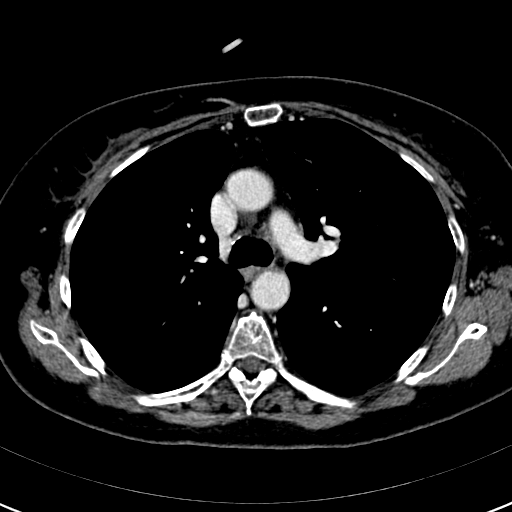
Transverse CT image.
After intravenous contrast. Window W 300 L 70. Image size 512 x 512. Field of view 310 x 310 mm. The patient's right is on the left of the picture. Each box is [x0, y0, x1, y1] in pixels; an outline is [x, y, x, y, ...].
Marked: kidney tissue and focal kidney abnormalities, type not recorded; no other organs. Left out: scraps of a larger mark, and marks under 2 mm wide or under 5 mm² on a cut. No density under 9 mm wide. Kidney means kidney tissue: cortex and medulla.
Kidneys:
No kidney is on this slice, which lies about 15 cm above the level of the kidneys.